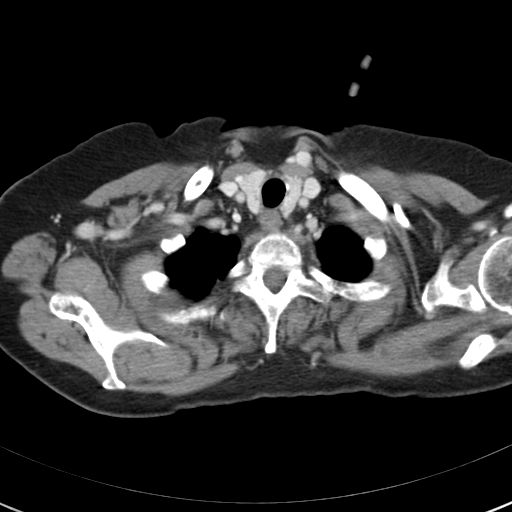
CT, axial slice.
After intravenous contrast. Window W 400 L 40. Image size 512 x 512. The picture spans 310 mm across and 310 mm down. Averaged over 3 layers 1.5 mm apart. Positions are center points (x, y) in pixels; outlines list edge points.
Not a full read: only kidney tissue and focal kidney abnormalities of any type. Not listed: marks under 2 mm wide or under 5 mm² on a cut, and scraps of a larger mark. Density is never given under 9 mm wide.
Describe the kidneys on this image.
This slice is about 24 cm above the level of the kidneys and shows no kidney.